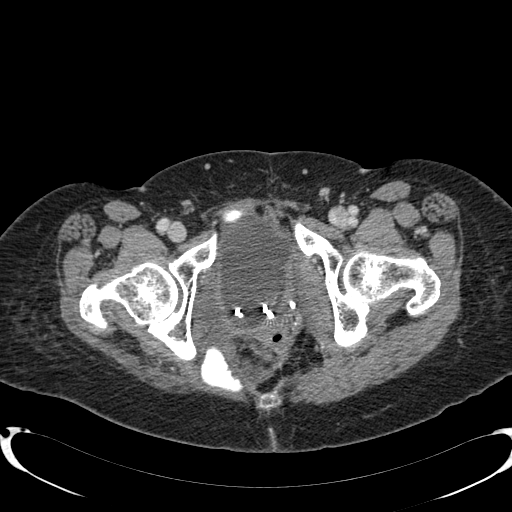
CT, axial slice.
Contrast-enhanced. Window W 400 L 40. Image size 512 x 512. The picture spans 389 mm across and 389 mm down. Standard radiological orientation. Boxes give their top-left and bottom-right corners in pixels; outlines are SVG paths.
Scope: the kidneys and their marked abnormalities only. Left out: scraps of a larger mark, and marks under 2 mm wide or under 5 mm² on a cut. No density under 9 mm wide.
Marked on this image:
The slice lies below the level of the kidneys, by about 19 cm; no kidney tissue is cut.